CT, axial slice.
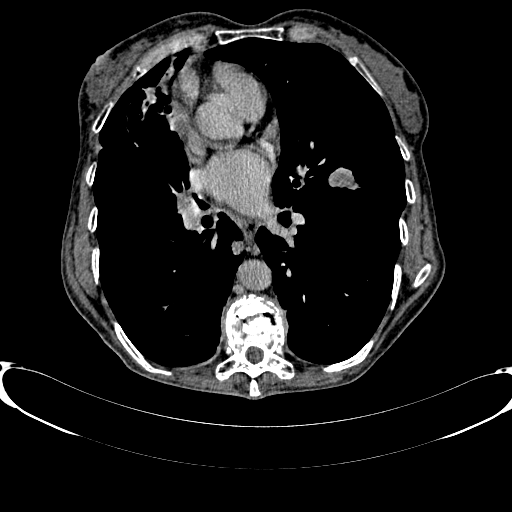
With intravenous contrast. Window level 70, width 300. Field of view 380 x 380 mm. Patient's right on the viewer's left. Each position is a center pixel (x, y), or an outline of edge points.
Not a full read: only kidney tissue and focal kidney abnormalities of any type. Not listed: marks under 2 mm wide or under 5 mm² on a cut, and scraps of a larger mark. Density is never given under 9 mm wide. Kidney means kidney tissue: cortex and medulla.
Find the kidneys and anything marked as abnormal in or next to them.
This slice is about 8 cm above the level of the kidneys and shows no kidney.